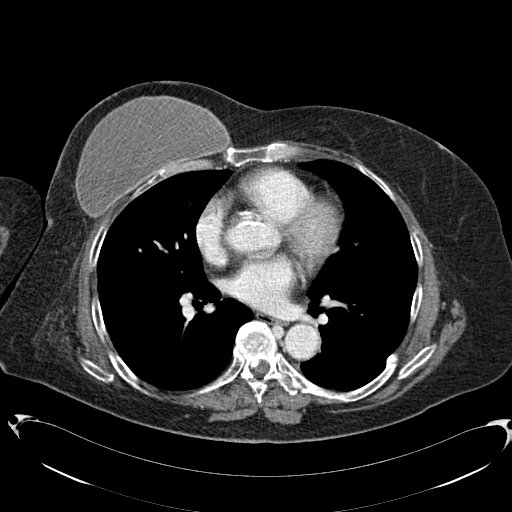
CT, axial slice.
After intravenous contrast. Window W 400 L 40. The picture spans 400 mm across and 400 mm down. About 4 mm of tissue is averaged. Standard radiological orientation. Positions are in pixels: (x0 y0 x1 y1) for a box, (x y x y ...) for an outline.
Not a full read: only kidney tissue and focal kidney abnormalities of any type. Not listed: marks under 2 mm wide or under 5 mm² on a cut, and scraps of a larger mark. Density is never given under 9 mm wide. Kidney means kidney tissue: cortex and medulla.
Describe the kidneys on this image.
The slice lies above the level of the kidneys, by roughly 12 cm; no kidney tissue is cut.